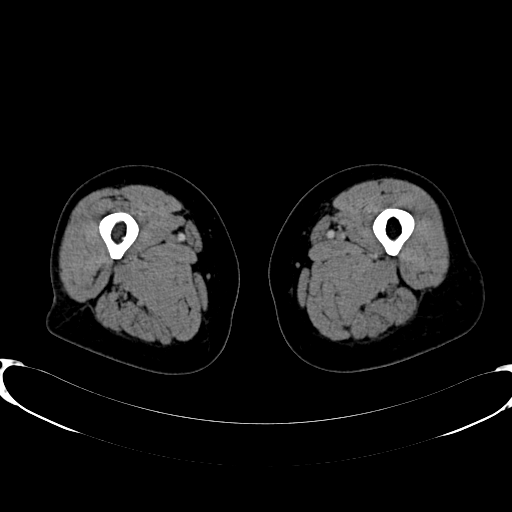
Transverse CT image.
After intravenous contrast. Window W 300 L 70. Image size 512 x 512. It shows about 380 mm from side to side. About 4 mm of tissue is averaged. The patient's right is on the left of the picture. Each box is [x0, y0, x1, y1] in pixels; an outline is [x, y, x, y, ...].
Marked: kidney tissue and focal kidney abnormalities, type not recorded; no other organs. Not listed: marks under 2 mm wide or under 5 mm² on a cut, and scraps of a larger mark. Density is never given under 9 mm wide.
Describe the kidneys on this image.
This slice is about 32 cm below the level of the kidneys and shows no kidney.